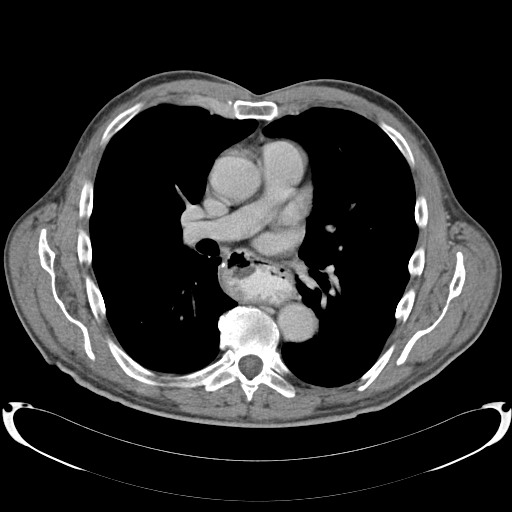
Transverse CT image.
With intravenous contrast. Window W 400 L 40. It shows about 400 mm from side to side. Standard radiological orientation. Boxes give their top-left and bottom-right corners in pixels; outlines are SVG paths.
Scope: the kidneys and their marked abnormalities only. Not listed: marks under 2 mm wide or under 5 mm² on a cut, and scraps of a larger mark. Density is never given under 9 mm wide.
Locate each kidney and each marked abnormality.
This slice is roughly 9 cm above the level of the kidneys and shows no kidney.